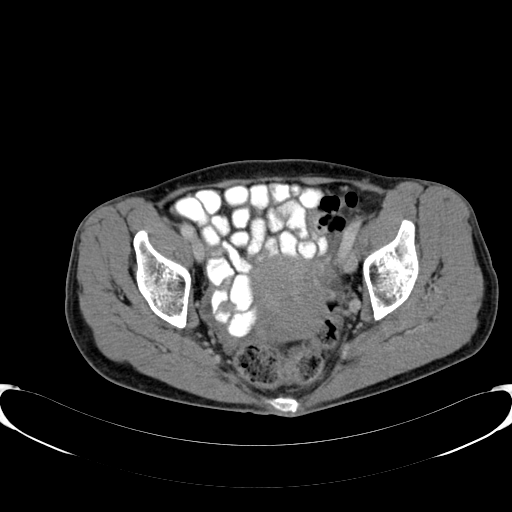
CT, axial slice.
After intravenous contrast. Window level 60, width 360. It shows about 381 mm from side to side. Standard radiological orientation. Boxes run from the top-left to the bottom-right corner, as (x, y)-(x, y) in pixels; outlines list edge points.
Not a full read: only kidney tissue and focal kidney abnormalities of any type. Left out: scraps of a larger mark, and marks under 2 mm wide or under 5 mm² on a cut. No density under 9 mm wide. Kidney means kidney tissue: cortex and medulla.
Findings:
This slice is roughly 10 cm below the level of the kidneys and shows no kidney.